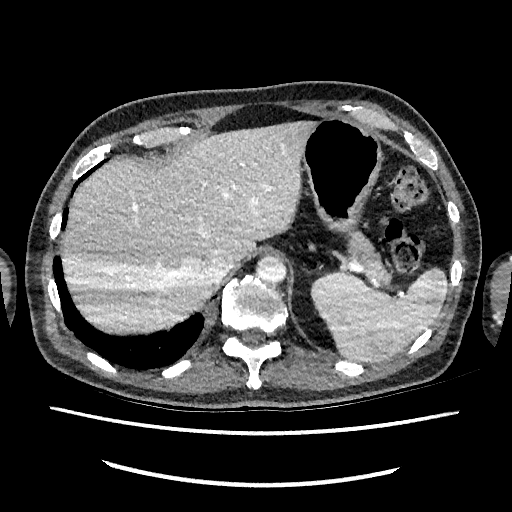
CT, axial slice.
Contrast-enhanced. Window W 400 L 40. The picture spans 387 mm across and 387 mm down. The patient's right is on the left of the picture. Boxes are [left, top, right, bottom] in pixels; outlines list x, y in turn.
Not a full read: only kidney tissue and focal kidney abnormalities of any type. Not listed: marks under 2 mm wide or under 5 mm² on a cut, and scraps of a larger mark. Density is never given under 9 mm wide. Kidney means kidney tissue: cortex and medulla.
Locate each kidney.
This slice is less than 3 cm above the level of the kidney and shows no kidney.
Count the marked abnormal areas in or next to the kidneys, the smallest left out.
None.